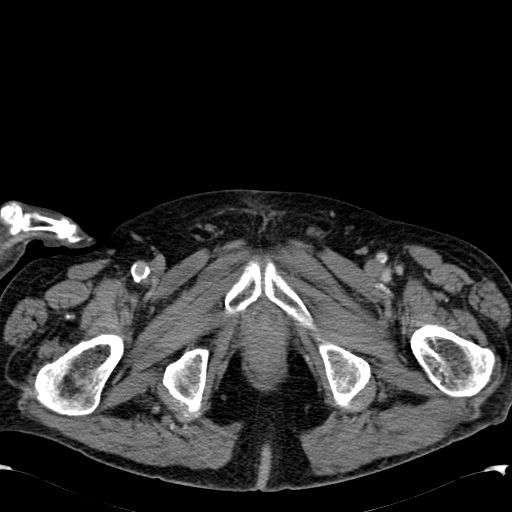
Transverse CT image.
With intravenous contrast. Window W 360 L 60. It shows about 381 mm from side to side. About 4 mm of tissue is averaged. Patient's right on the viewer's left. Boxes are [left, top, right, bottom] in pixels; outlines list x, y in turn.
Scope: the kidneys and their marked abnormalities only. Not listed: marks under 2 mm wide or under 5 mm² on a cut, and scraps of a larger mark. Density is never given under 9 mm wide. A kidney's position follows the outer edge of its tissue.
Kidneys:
This slice is about 23 cm below the level of the kidneys and shows no kidney.